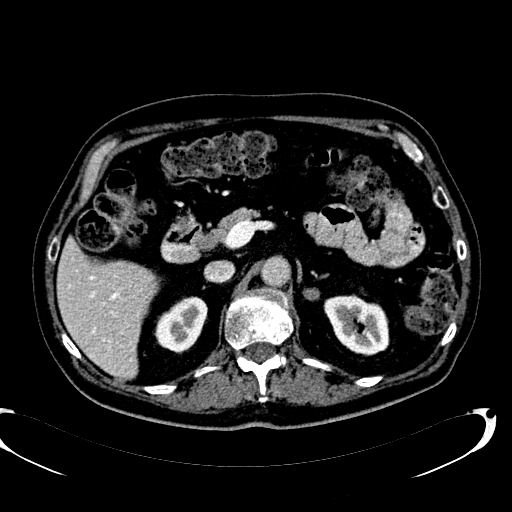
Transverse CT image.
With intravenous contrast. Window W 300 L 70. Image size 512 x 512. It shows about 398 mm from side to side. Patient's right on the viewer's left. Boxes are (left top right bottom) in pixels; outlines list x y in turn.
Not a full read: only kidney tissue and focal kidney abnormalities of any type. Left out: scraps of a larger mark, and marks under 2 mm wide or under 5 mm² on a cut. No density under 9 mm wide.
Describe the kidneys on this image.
Right kidney (154 296 209 354), cut through its upper pole. Left kidney (322 293 391 357), cut through its upper pole.
No focal lesion is recorded in either kidney on this cut.